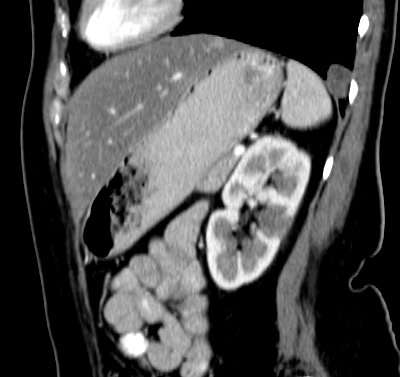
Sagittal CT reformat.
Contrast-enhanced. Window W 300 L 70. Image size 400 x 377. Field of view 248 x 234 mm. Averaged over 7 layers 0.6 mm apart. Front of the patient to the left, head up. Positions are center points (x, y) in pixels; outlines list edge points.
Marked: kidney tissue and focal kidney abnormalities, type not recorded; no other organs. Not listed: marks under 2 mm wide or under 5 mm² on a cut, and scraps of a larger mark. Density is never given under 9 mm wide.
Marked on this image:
Left kidney tissue: outline (263, 137) (281, 139) (291, 143) (309, 155) (312, 168) (309, 175) (308, 183) (305, 187) (304, 193) (295, 214) (284, 215) (281, 219) (277, 220) (273, 224) (273, 229) (270, 231) (270, 232) (276, 239) (280, 240) (280, 244) (269, 266) (253, 282) (245, 283) (237, 290) (224, 290) (214, 283) (213, 277) (209, 271) (207, 263) (206, 230) (208, 220) (213, 213) (218, 212) (220, 210) (224, 210) (226, 208) (222, 199) (224, 187) (227, 184) (244, 153) (253, 141).
The left kidney has a focal abnormality of 18 by 13 mm, posterior mid portion, outline (282, 215) (293, 215) (294, 216) (293, 224) (287, 233) (288, 234) (287, 241) (285, 243) (281, 242) (278, 239) (275, 239) (269, 230) (273, 227) (273, 223) (275, 220) (280, 219); average density 75 HU, darker than the nearby kidney tissue (about 100 HU).